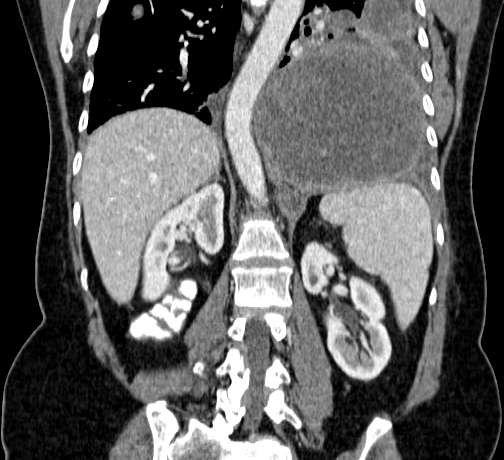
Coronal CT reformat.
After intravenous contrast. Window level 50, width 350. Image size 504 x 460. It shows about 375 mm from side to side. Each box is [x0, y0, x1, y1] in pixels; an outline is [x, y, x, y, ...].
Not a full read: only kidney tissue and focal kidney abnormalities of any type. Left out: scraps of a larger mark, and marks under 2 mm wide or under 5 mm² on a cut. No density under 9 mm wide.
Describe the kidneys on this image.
Right kidney tissue: outline [211, 183, 215, 183, 221, 187, 224, 196, 223, 225, 225, 240, 221, 249, 216, 254, 210, 254, 204, 250, 196, 238, 198, 229, 195, 223, 192, 220, 182, 220, 176, 229, 174, 250, 167, 260, 166, 271, 171, 278, 169, 282, 169, 286, 165, 289, 164, 294, 157, 298, 154, 302, 143, 300, 143, 259, 148, 247, 148, 240, 154, 226, 158, 223, 163, 214, 170, 210, 173, 210, 178, 206, 178, 204, 186, 200, 188, 196, 197, 193]. Left kidney tissue: in two parts, outline [309, 244, 319, 244, 323, 246, 329, 251, 332, 256, 334, 256, 337, 259, 336, 264, 327, 264, 322, 269, 323, 273, 328, 277, 328, 280, 326, 282, 326, 286, 321, 292, 309, 292, 304, 286, 303, 275, 301, 270, 301, 260, 303, 257, 303, 253] and outline [353, 278, 358, 278, 368, 284, 371, 284, 380, 294, 385, 304, 385, 316, 378, 320, 387, 327, 391, 343, 391, 355, 389, 362, 381, 373, 371, 381, 361, 381, 359, 379, 355, 379, 353, 377, 349, 377, 346, 375, 336, 363, 327, 347, 327, 319, 330, 317, 337, 318, 342, 321, 350, 335, 350, 340, 346, 341, 351, 343, 353, 347, 357, 347, 361, 353, 365, 353, 367, 351, 364, 345, 365, 343, 369, 348, 371, 346, 371, 338, 365, 328, 369, 320, 354, 304, 352, 300, 352, 293, 349, 285].
No abnormality is recorded in either kidney on this cut.